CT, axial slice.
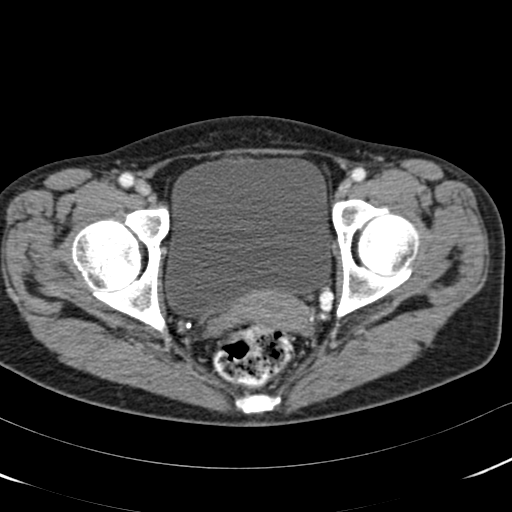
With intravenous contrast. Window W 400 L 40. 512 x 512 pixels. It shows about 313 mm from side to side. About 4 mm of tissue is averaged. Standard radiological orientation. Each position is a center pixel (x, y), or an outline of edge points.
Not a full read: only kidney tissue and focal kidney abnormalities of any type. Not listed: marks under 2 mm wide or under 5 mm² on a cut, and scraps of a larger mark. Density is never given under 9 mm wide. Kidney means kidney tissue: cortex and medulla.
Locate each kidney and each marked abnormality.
No kidney is on this slice, which lies roughly 16 cm below the level of the kidneys.